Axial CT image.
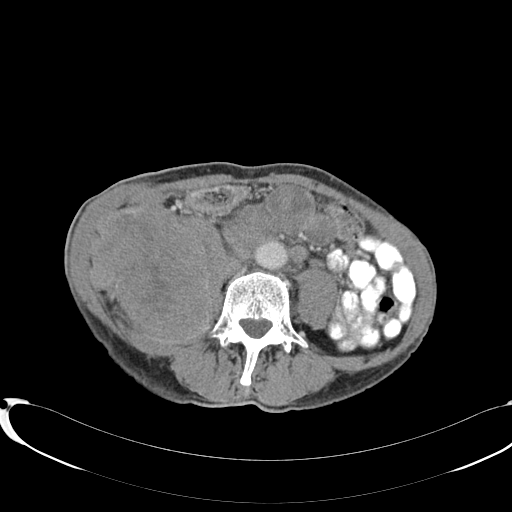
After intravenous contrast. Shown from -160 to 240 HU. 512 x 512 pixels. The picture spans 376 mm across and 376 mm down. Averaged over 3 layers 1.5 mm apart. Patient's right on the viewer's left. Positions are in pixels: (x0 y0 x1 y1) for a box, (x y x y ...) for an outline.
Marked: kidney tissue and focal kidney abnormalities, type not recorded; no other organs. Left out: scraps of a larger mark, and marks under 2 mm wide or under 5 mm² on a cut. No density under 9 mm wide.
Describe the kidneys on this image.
No kidney is on this slice, which lies about 3 cm below the level of the kidneys.